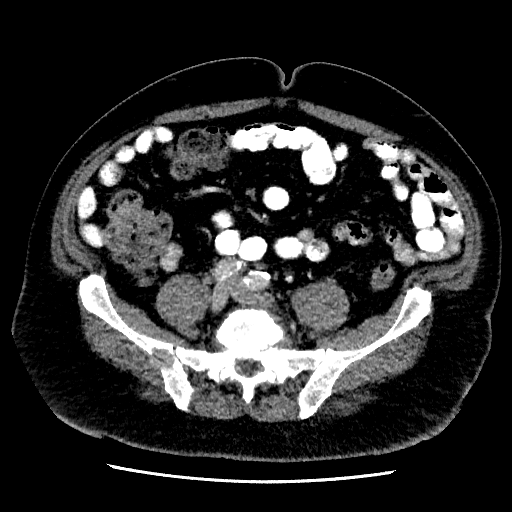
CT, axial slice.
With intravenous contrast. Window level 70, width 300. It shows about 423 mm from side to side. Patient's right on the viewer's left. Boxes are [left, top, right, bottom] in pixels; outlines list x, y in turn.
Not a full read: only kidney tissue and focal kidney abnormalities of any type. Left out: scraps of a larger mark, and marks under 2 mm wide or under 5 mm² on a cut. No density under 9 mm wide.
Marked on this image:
This slice is about 3 cm below the level of the kidneys and shows no kidney.